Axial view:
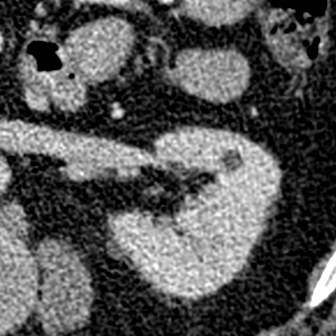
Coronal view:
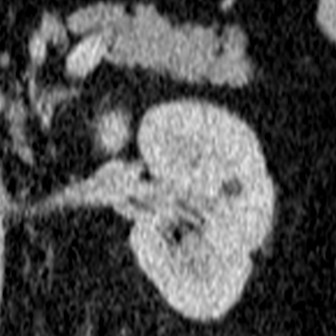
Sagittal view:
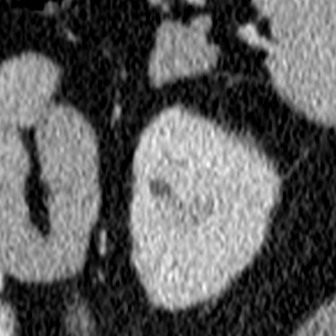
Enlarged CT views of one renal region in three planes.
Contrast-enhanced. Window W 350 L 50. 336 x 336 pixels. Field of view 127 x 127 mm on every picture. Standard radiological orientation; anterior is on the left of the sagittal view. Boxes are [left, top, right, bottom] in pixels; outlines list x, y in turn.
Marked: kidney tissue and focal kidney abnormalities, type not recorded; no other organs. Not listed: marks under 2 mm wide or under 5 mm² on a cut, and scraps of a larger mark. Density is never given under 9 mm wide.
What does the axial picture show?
The left renal parenchyma is at [103, 123, 280, 298], cut through its interpolar region.
- The left kidney has a focal abnormality of 9 x 8 mm, anterolateral part, at [218, 146, 245, 174].
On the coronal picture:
Left kidney tissue: in two parts, [99, 116, 127, 154] and outline [169, 103, 194, 103, 203, 105, 226, 113, 242, 121, 252, 139, 258, 146, 264, 174, 276, 200, 271, 212, 268, 225, 256, 252, 250, 272, 246, 277, 235, 301, 226, 309, 208, 318, 187, 317, 169, 303, 152, 279, 145, 273, 141, 265, 141, 261, 137, 257, 132, 241, 134, 224, 146, 211, 153, 207, 157, 201, 157, 189, 155, 182, 152, 174, 138, 151, 141, 145, 141, 121, 144, 115, 153, 107].
- Focal abnormality of the left kidney, 9 x 8 mm, at [218, 174, 244, 201].
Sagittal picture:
Left kidney [127, 110, 276, 309].
10 x 8 mm focal abnormality of the left kidney, anterior part, at [147, 174, 174, 201].
The focal abnormality at [218, 146, 245, 174] (axial), [218, 174, 244, 201] (coronal) and [147, 174, 174, 201] (sagittal) is one and the same: left kidney, anterolateral part, at the junction of the lower pole and interpolar region, 9 mm wide, 9 mm deep and 9 mm tall on these cuts.